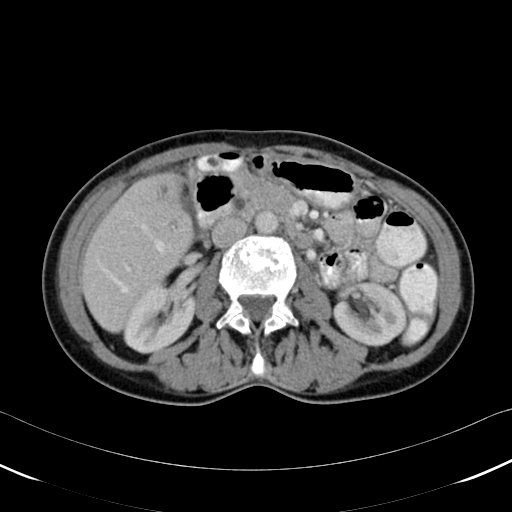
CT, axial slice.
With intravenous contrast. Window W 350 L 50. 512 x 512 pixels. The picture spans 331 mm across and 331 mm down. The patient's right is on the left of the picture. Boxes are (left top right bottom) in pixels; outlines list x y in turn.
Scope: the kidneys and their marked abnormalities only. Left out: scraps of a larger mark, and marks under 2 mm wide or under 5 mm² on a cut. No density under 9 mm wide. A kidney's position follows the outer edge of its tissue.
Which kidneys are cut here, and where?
The right renal parenchyma is at (122 281 197 355). The left renal parenchyma is at (332 281 407 348).
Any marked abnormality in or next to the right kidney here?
No. The right kidney shows no marked lesion here.
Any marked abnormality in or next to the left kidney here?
No. The left kidney shows no marked lesion here.